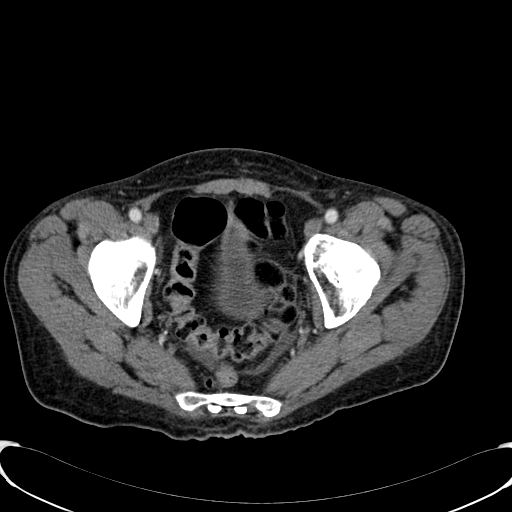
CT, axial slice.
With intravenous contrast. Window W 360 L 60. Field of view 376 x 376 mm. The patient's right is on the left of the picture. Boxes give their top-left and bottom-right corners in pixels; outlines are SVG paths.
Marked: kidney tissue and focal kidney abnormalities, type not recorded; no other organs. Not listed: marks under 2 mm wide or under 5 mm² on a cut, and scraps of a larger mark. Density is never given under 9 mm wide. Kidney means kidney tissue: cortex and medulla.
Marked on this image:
No kidney is on this slice, which lies roughly 14 cm below the level of the kidneys.